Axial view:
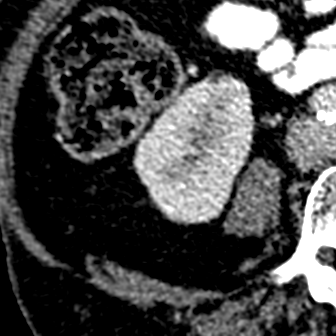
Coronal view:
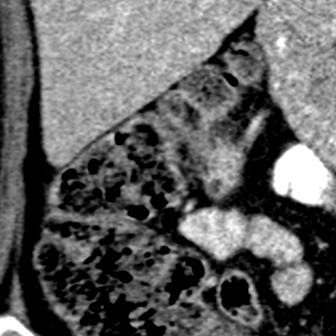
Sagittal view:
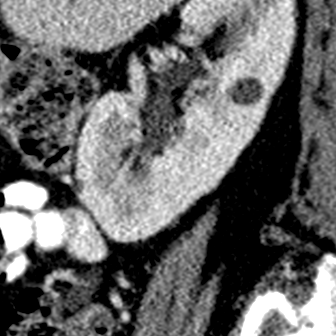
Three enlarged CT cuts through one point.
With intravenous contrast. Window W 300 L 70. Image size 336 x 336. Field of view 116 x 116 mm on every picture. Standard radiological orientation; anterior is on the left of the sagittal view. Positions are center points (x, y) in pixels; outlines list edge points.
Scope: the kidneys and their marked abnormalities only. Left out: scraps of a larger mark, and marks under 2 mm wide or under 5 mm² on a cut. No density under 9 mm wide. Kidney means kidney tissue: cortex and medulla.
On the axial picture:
Right kidney tissue: outline (222, 77) (226, 79) (236, 79) (246, 84) (246, 89) (250, 97) (250, 114) (254, 116) (254, 139) (250, 141) (250, 150) (246, 162) (241, 165) (238, 168) (237, 173) (233, 175) (231, 188) (227, 190) (224, 204) (222, 208) (218, 210) (218, 214) (211, 217) (208, 221) (200, 221) (198, 223) (191, 221) (176, 221) (174, 217) (161, 212) (156, 205) (156, 201) (150, 197) (147, 186) (141, 182) (139, 169) (135, 167) (134, 159) (139, 154) (141, 142) (147, 138) (147, 134) (152, 127) (155, 126) (158, 119) (166, 113) (167, 108) (175, 103) (176, 99) (191, 88) (195, 88) (197, 84) (204, 81) (206, 78) (215, 84), at the level of its lower pole.
Focal lesion of the right kidney, at center (216, 79); smaller than 5 mm in this plane.
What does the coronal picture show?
Right kidney tissue: outline (222, 143) (228, 143) (234, 147) (237, 151) (238, 158) (238, 170) (235, 176) (235, 181) (232, 186) (224, 191) (221, 191) (220, 184) (217, 181) (215, 181) (210, 186) (207, 186) (206, 184) (207, 172) (214, 151) (217, 146).
Focal lesion of the right kidney, at center (216, 186); smaller than 5 mm in this plane.
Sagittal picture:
Right kidney tissue: outline (191, 0) (295, 0) (296, 31) (294, 44) (280, 82) (266, 102) (263, 115) (255, 134) (244, 147) (232, 167) (223, 175) (219, 183) (214, 188) (202, 194) (162, 230) (145, 240) (121, 243) (109, 236) (93, 217) (80, 197) (83, 183) (76, 179) (75, 168) (81, 134) (99, 99) (110, 91) (121, 90) (134, 91) (135, 93) (135, 136) (129, 150) (132, 164) (135, 168) (142, 169) (157, 160) (180, 134) (183, 128) (184, 114) (186, 110) (192, 101) (204, 91) (206, 64) (220, 58) (229, 47) (231, 41) (231, 33) (224, 24) (218, 24) (213, 31) (205, 37) (191, 37) (190, 32) (184, 28) (182, 22) (183, 9) (cut off by the picture's edge).
Right renal focal lesion, at center (78, 186); smaller than 5 mm in this plane. The right kidney has a focal lesion of 1.2 x 1.0 cm, posterior part, outline (247, 77) (255, 78) (261, 83) (263, 88) (261, 98) (255, 104) (248, 106) (233, 103) (229, 99) (228, 95) (229, 90) (236, 81).
Axial center (216, 79), coronal center (216, 186) and sagittal center (78, 186) show the same focal lesion: right kidney, anterior lower pole, under 5 mm on the axial cut.